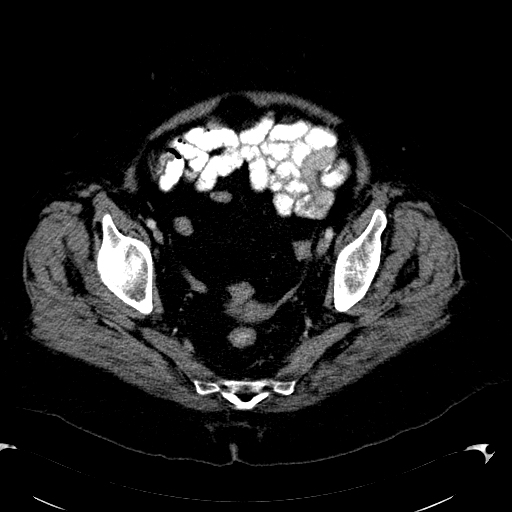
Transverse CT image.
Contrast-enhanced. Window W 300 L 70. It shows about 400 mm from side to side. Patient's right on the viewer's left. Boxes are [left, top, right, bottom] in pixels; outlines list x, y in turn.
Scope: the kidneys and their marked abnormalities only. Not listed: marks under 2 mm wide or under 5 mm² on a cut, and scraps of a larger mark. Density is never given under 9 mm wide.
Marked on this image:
No kidney is on this slice, which lies roughly 14 cm below the level of the kidneys.